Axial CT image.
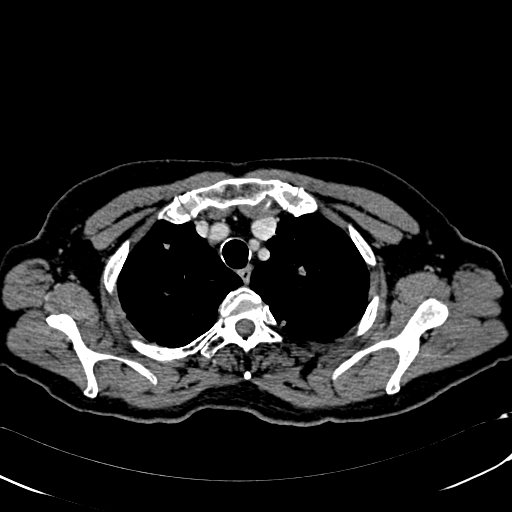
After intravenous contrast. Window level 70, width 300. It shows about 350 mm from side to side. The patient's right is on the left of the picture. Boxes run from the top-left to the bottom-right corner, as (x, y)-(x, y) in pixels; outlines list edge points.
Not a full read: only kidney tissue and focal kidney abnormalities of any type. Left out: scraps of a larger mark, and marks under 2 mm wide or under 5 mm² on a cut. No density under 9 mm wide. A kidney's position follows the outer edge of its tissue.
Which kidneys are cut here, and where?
This slice is roughly 24 cm above the level of the kidneys and shows no kidney.
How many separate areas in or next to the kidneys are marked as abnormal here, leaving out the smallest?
None.